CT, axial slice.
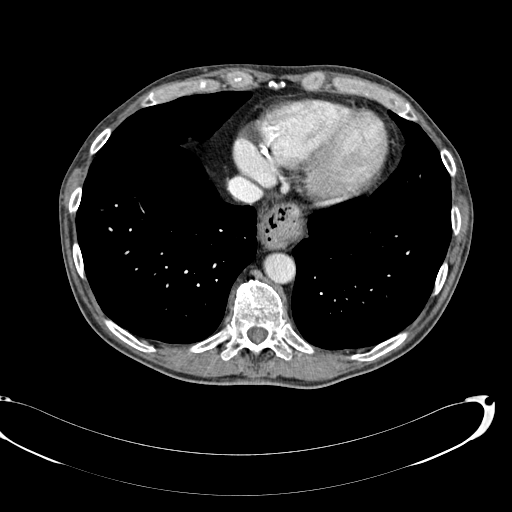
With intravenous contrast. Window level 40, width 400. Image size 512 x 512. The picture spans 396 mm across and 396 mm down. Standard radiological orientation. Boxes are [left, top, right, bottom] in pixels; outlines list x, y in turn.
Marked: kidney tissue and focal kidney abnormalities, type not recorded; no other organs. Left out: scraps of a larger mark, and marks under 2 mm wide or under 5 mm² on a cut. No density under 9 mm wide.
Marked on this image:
No kidney is on this slice, which lies roughly 5 cm above the level of the kidney.